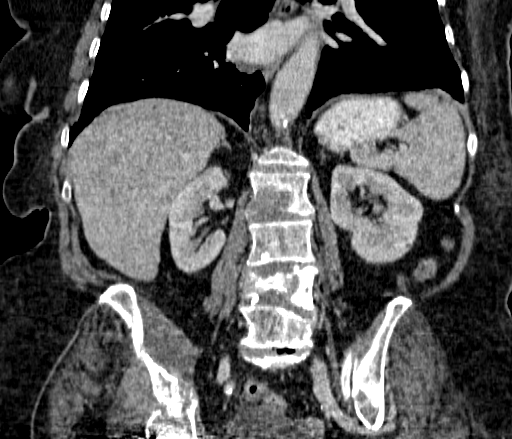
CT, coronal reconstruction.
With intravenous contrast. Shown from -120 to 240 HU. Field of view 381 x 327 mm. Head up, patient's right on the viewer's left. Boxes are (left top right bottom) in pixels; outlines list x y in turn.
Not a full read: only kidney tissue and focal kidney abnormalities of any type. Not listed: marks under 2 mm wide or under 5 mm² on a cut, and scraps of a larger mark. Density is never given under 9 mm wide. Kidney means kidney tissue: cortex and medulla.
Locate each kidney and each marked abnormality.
Right kidney (167 165 230 276). Left kidney (328 163 424 266).
No focal lesion is recorded in either kidney on this cut.